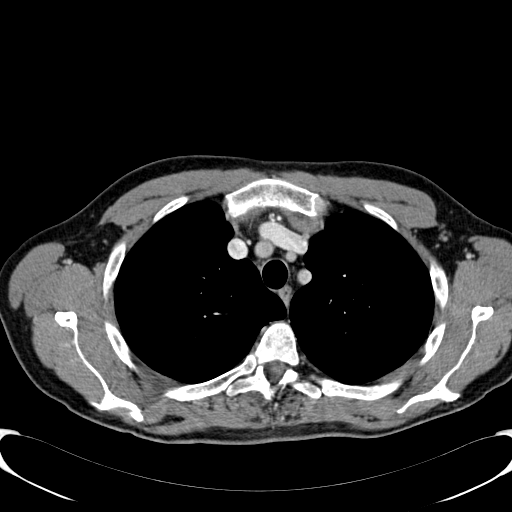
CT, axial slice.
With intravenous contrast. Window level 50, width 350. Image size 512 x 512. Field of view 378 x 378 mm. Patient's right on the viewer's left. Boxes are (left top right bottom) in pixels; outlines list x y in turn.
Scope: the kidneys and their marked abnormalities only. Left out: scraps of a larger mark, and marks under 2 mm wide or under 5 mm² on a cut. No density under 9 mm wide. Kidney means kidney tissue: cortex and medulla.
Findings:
The slice lies above the level of the kidney, by about 24 cm; no kidney tissue is cut.